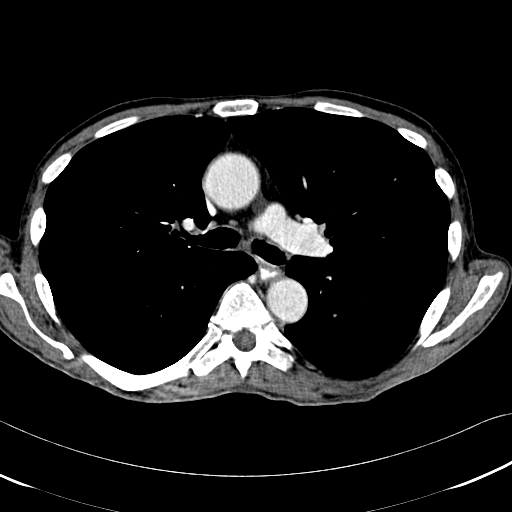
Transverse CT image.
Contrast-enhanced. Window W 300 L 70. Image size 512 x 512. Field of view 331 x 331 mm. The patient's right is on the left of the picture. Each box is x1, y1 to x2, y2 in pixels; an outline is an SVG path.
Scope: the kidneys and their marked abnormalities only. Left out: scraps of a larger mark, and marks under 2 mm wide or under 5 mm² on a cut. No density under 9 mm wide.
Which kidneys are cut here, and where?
The slice lies above the level of the kidneys, by roughly 13 cm; no kidney tissue is cut.
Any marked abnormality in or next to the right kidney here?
No.
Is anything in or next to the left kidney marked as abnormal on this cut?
No.